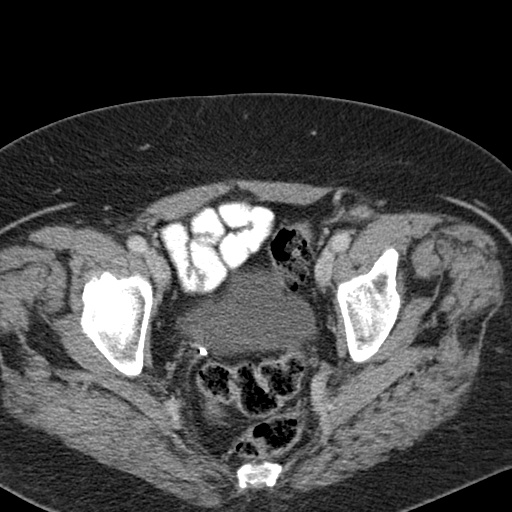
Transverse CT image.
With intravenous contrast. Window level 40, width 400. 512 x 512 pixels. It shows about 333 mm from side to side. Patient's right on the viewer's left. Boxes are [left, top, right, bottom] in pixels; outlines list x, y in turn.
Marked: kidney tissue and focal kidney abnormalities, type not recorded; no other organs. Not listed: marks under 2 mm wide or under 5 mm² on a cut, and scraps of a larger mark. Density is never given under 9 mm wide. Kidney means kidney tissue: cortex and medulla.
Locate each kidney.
The slice lies below the level of the kidneys, by about 13 cm; no kidney tissue is cut.
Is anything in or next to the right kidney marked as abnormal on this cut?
No.
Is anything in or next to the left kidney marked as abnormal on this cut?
No.